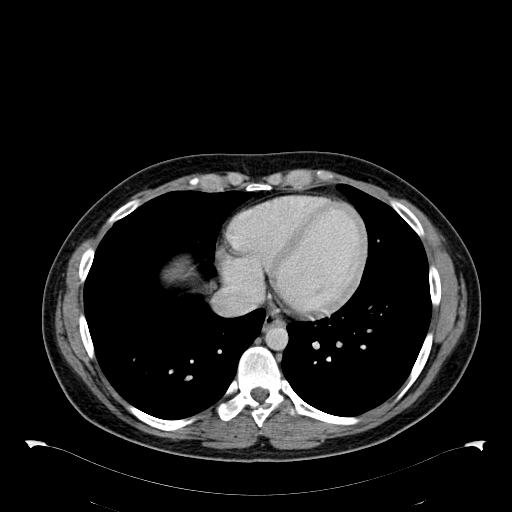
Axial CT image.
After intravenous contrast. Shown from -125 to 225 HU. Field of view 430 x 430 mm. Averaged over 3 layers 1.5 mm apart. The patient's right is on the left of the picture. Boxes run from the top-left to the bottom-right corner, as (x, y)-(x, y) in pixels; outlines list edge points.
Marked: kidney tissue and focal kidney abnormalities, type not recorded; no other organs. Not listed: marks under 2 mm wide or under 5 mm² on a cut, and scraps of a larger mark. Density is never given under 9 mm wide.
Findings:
The slice lies above the level of the kidneys, by about 9 cm; no kidney tissue is cut.